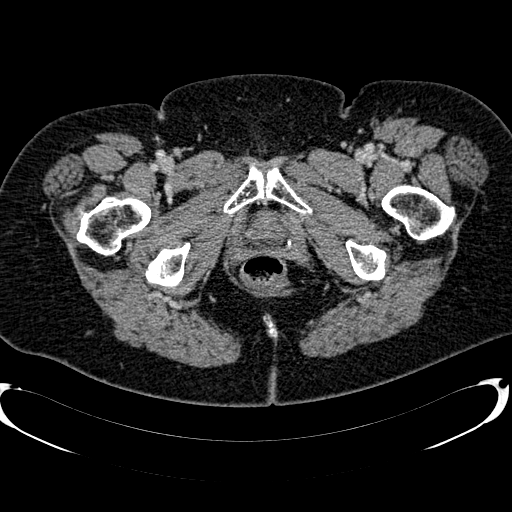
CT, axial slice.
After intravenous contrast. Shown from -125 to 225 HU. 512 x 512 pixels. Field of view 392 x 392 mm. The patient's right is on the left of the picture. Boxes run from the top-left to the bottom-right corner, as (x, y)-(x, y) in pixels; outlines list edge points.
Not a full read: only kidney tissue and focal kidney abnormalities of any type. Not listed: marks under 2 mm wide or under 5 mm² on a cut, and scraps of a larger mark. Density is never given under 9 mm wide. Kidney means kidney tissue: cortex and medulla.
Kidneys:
No kidney is on this slice, which lies about 19 cm below the level of the kidneys.